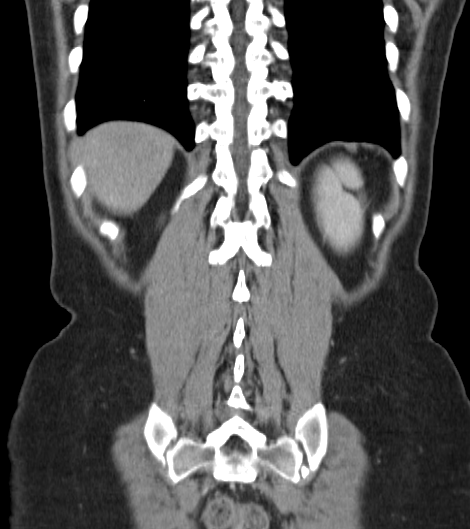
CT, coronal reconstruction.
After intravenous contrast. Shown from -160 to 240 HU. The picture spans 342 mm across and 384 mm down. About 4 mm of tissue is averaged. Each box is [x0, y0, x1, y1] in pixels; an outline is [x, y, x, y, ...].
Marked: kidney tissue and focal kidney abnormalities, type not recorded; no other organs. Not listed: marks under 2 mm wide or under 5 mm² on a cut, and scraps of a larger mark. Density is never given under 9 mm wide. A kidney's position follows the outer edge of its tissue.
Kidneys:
The right kidney is not seen on this cut. Left kidney tissue: [312, 155, 367, 252].
No focal lesion is recorded in the left kidney on this cut.